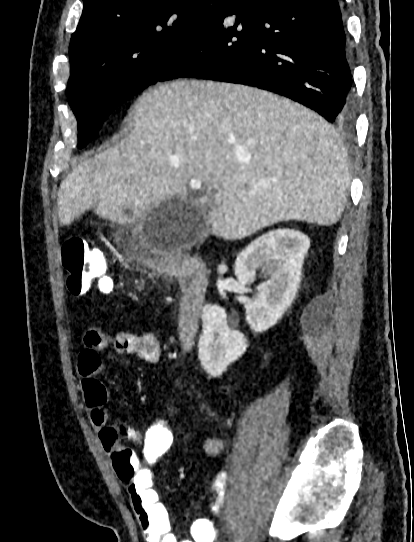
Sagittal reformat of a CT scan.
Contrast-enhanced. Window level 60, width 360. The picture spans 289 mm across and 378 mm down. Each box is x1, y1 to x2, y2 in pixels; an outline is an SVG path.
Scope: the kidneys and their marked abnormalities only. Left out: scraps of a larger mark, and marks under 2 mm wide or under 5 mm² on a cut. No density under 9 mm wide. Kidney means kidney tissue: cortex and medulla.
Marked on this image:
Right kidney tissue: in two parts, outline M207 304L217 305L225 313L226 323L231 327L242 332L247 340L245 351L220 377H210L201 365L200 359V340L205 331L203 309Z and outline M281 227H292L300 230L307 236L310 242L308 252L306 254L304 266L302 269L301 286L296 295L295 301L278 324L267 332L257 334L252 331L246 319L245 300L253 294V288L265 282L268 279V278L265 275H263L260 270L252 284L241 281L235 273L236 260L240 252L244 250L254 240L266 234L270 230Z.
No focal abnormality is marked in the right kidney on this image.